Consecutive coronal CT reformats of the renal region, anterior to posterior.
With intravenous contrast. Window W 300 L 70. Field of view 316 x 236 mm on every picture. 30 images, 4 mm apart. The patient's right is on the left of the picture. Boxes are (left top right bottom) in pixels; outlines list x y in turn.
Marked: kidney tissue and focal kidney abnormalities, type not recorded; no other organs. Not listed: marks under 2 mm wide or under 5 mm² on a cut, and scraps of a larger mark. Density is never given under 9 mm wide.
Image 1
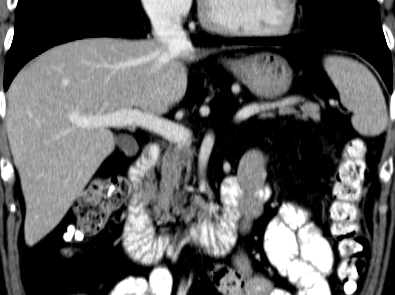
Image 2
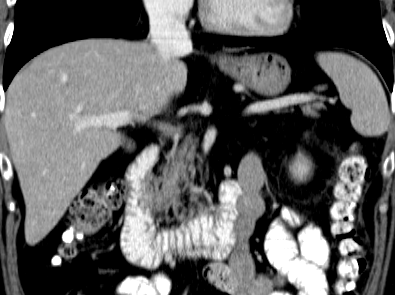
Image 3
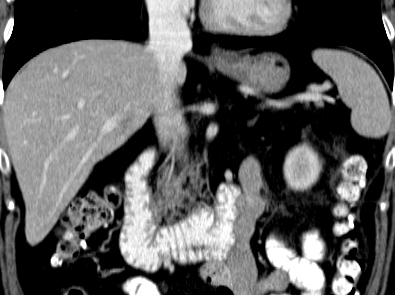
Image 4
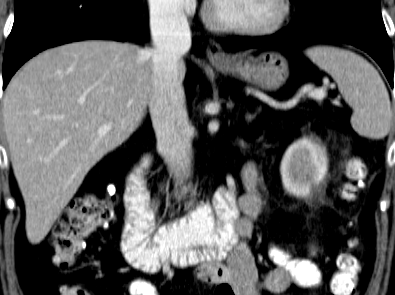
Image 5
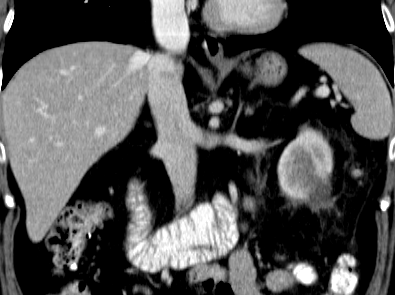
The left kidney comes into view on image 2. On image 4, left kidney outline (309 135 319 143 324 145 329 160 327 180 324 182 316 182 310 185 310 188 313 190 311 198 296 199 292 197 283 186 281 178 281 161 290 145). A focal abnormality on the left continues beyond image 5.
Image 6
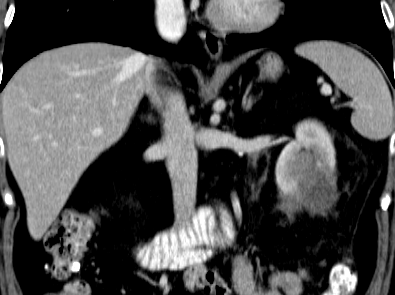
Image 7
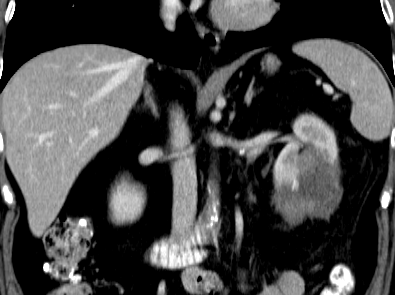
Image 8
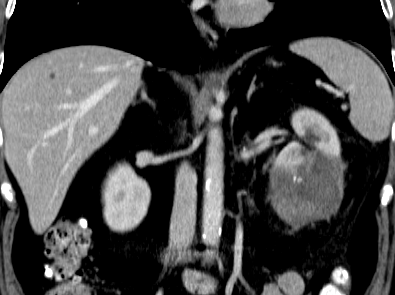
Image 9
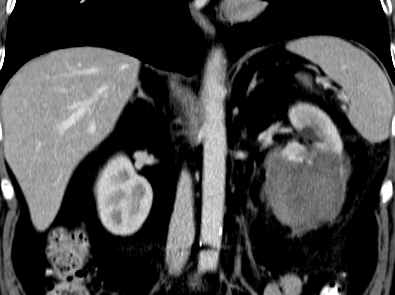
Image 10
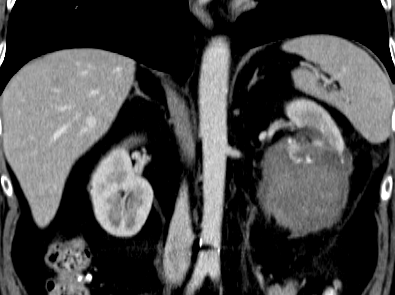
The right kidney comes into view on image 7. Image 9: right kidney (92 152 155 238) and left kidney outline (297 105 314 106 323 110 330 117 340 134 344 151 343 154 337 154 337 152 332 147 319 149 317 147 310 146 303 153 308 154 306 158 306 162 289 162 286 160 285 157 281 154 281 148 289 144 291 139 298 134 290 119 290 110). The right kidney has a focal abnormality of 6 mm, anterolateral part, at the junction of the lower third and middle third, seen on image 10, (86 183 94 192). A focal abnormality on the left continues beyond image 10.
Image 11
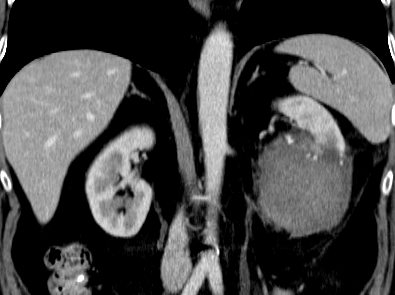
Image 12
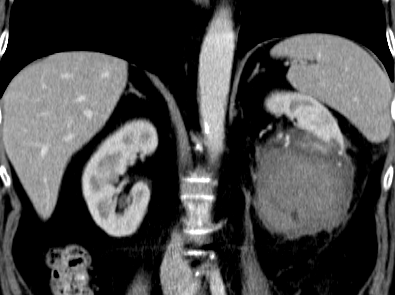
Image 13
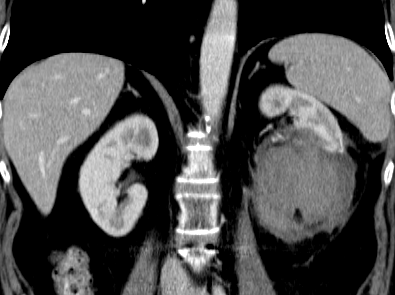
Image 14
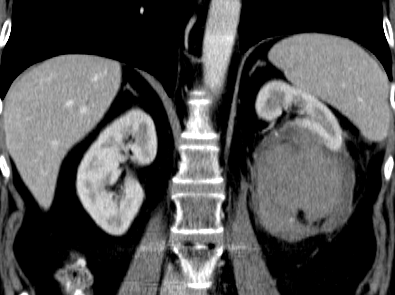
Image 13: right kidney (77 113 161 239) and left kidney outline (274 85 291 87 300 92 308 94 329 109 335 116 342 134 345 136 346 153 343 154 340 150 326 150 328 144 325 141 322 141 319 137 316 137 303 128 292 126 291 121 293 118 288 111 286 111 272 118 267 117 260 110 261 94 268 87). The left kidney shows a focal abnormality that goes on past image 14.
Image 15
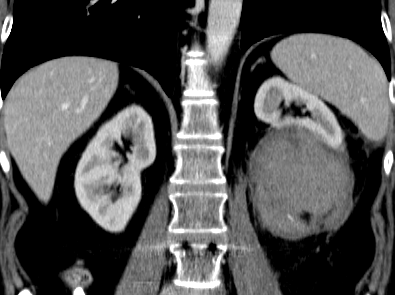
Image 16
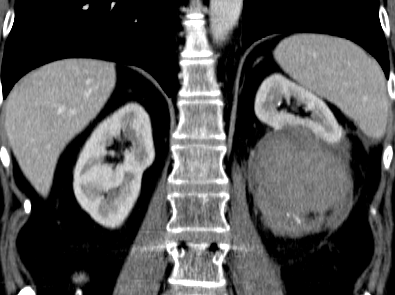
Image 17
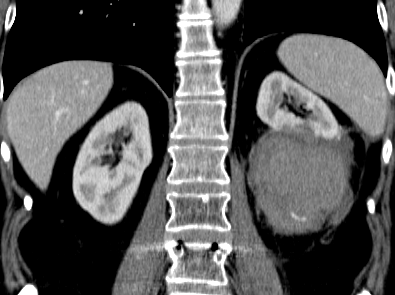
On image 15, right kidney (72 103 158 235) and left kidney outline (274 76 279 76 295 84 302 90 310 94 314 94 332 111 345 134 345 144 343 146 344 148 334 148 329 146 324 141 323 137 314 135 304 125 283 124 281 129 276 130 272 126 258 118 254 108 257 91 263 82). The left kidney shows a focal abnormality that goes on past image 17.
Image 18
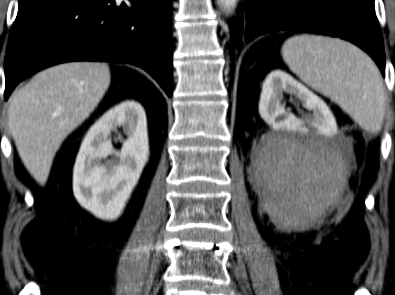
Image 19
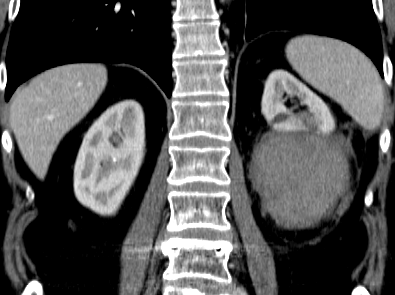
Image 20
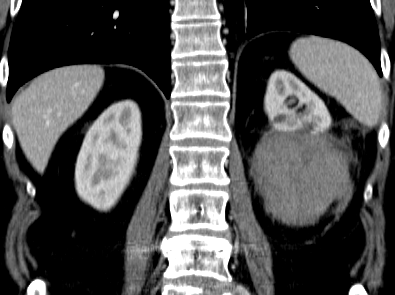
Image 18: right kidney (71 96 150 223) and left kidney outline (274 70 285 71 317 94 330 109 334 116 336 126 344 135 318 135 313 131 315 128 313 124 302 124 301 125 303 129 301 130 291 128 279 128 276 130 270 129 262 118 259 109 263 82 267 75). The left kidney has a focal abnormality of 15 mm, seen from image 18 to 20; on image 19 it is at (271 111 290 125). A further focal abnormality on the left goes on past image 20.
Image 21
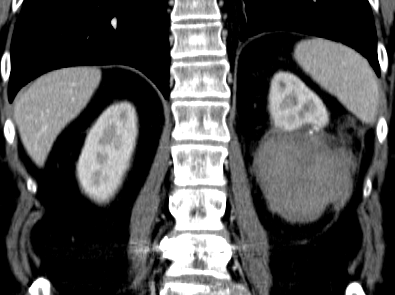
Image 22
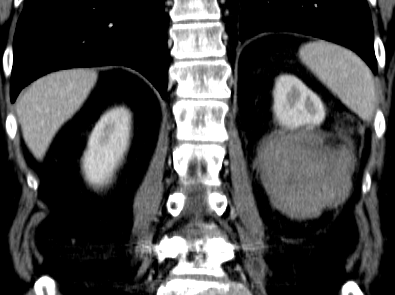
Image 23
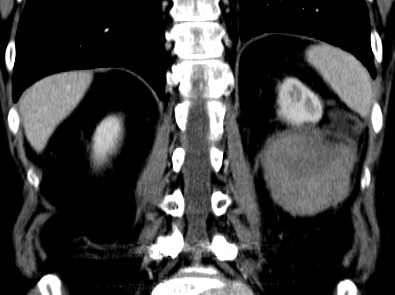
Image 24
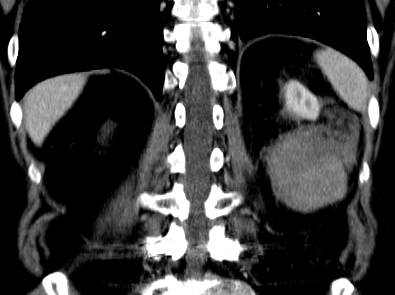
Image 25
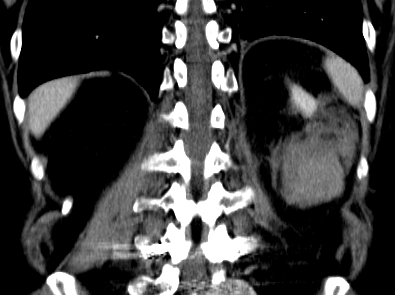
On image 24, left kidney (281 77 326 126). The left kidney shows a focal abnormality that goes on past image 25. The right kidney ends on image 23.
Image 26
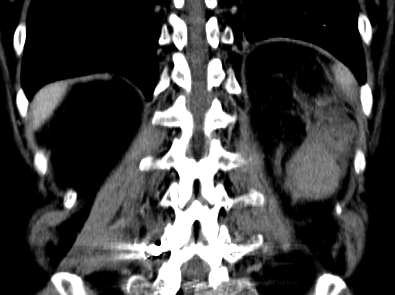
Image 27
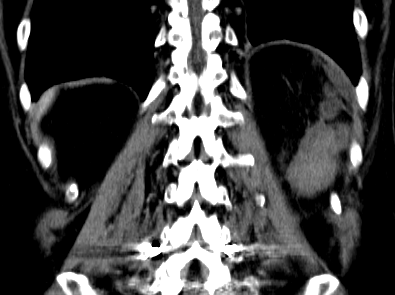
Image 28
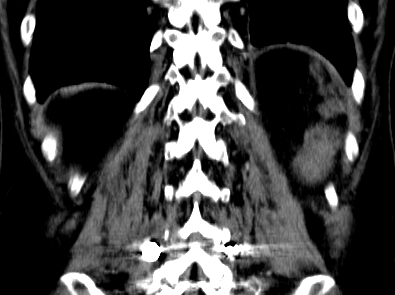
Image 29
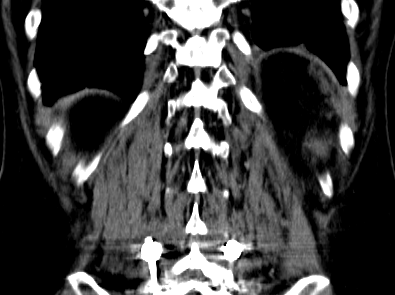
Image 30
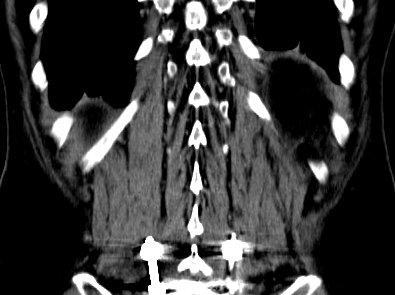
96 mm focal abnormality of the left kidney, seen from image 4 to 29; on image 15 it is at outline (282 124 305 125 315 135 324 137 324 140 330 146 336 148 344 148 349 154 350 172 353 179 353 206 343 224 339 227 339 229 324 230 297 240 290 240 277 235 273 235 267 228 262 225 261 218 254 207 253 193 250 186 250 158 268 131 280 129); mean about 55 HU, hypodense to the adjacent parenchyma (120 HU). The left kidney ends on image 26.
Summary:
Right kidney: about 12 cm long, about 190 mL of kidney tissue, one marked focal abnormality.
The left kidney has about 140 mL of tissue and two marked focal abnormalities.